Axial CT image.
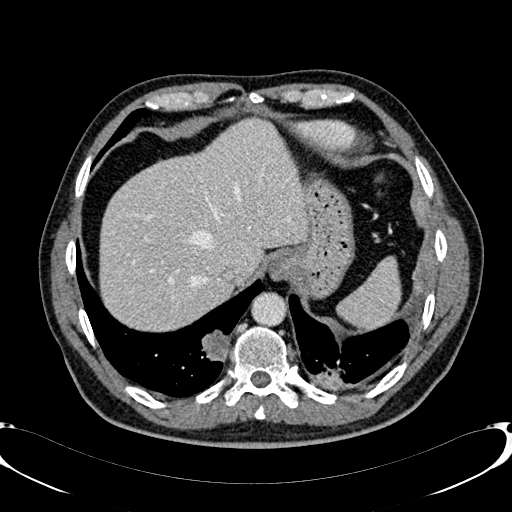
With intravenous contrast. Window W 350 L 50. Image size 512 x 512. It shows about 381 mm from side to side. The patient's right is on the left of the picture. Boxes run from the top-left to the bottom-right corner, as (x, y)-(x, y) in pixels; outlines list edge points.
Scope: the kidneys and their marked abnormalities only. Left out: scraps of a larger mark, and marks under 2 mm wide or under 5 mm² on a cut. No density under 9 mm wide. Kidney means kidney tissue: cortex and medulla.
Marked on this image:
The slice lies above the level of the kidneys, by about 6 cm; no kidney tissue is cut.